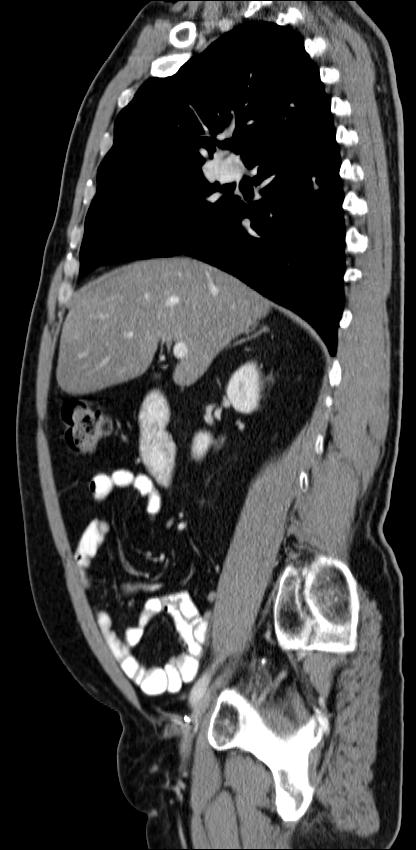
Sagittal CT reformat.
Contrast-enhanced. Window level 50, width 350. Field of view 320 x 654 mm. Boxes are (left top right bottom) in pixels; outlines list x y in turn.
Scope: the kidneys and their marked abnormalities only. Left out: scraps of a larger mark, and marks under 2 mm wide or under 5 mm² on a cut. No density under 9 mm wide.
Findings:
Right kidney tissue: in two parts, outline (198 432 202 433 208 432 213 437 208 450 204 455 193 456 191 451 193 449 194 437) and outline (247 362 257 363 256 366 262 375 259 382 260 395 258 398 258 403 256 409 251 414 239 413 236 411 231 404 226 390 230 377 244 363).